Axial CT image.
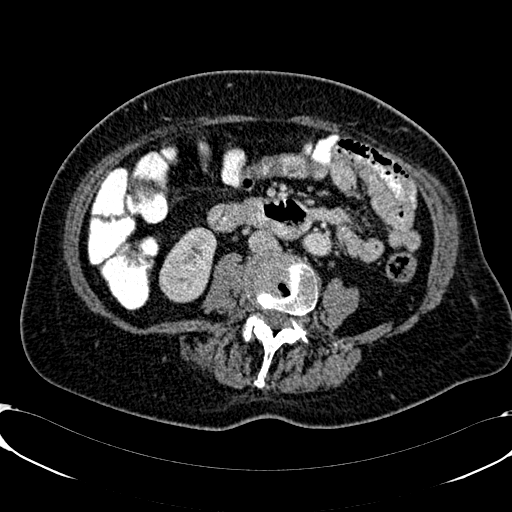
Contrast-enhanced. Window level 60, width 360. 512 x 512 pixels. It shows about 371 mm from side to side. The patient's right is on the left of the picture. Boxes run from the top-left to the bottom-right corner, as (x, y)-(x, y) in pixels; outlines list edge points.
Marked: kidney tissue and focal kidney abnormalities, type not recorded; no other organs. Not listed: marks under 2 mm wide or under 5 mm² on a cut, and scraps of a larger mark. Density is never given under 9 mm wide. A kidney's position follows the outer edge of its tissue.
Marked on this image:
The right renal parenchyma is at (156, 226)-(218, 305), at the level of its lower pole. The left kidney is not seen on this cut.
No focal abnormality is marked in the right kidney on this image.